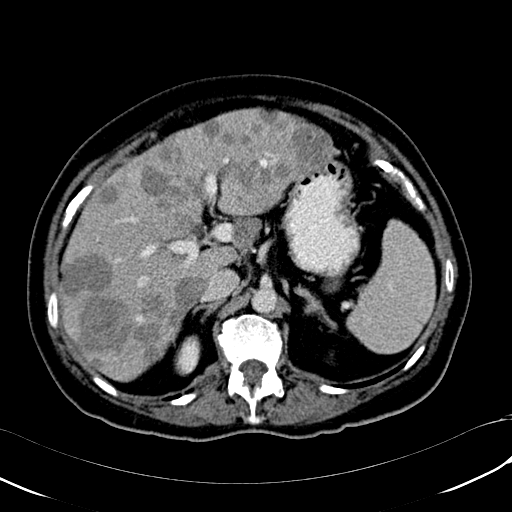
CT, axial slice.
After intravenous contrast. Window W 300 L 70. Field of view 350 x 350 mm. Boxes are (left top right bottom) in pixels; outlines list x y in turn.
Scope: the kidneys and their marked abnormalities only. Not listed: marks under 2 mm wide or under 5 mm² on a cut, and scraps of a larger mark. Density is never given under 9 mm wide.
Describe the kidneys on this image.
Right kidney tissue: outline (188 339 195 339 199 343 200 354 196 368 192 372 183 374 178 371 177 360 181 346), at the level of its upper pole. The left kidney ends at about this level.
No lesion is recorded in the right kidney on this cut.